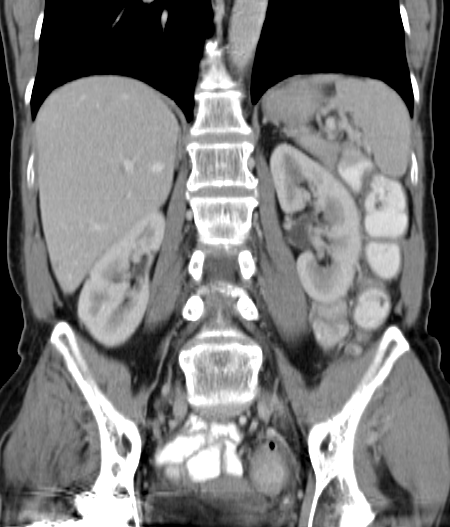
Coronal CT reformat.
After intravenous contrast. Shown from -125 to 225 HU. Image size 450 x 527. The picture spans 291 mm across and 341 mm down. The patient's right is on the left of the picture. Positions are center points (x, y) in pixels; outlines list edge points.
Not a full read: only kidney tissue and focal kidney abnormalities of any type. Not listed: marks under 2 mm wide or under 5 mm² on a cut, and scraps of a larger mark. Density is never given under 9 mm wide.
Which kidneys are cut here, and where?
Right kidney tissue: outline (153, 211) (159, 211) (162, 213) (165, 221) (164, 237) (160, 243) (160, 246) (153, 257) (146, 255) (132, 255) (128, 262) (127, 270) (129, 293) (130, 293) (140, 284) (140, 280) (144, 275) (148, 276) (149, 286) (147, 308) (134, 333) (124, 343) (115, 346) (103, 344) (95, 339) (82, 324) (82, 322) (79, 320) (78, 299) (86, 281) (90, 277) (90, 270) (96, 261) (120, 238) (128, 228) (140, 218). Left kidney tissue: outline (280, 145) (289, 145) (315, 161) (347, 189) (352, 200) (357, 205) (359, 214) (360, 239) (363, 250) (359, 259) (354, 281) (348, 294) (338, 301) (314, 302) (310, 299) (304, 287) (303, 280) (301, 278) (300, 270) (298, 267) (298, 258) (301, 253) (303, 251) (316, 252) (317, 260) (324, 266) (331, 262) (331, 259) (329, 256) (329, 247) (326, 241) (327, 238) (324, 236) (322, 226) (319, 222) (319, 213) (311, 202) (309, 201) (306, 206) (301, 210) (295, 212) (285, 212) (281, 209) (281, 204) (277, 195) (277, 191) (270, 169) (272, 152) (275, 148).
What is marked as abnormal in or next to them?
The left kidney shows no marked lesion here.